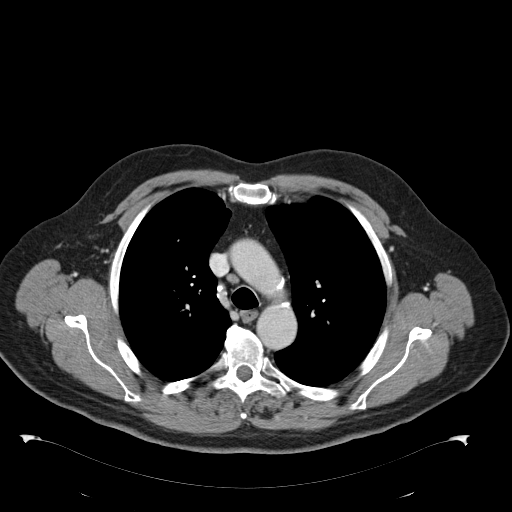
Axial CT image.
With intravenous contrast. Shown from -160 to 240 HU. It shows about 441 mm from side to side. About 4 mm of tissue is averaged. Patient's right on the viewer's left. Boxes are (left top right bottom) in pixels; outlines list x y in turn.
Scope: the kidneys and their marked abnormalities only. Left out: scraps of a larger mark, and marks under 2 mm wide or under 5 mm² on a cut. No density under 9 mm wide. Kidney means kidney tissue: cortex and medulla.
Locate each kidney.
No kidney is on this slice, which lies roughly 17 cm above the level of the kidneys.
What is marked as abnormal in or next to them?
None.